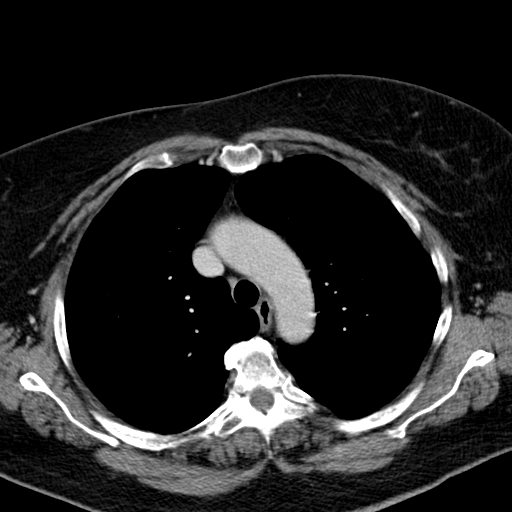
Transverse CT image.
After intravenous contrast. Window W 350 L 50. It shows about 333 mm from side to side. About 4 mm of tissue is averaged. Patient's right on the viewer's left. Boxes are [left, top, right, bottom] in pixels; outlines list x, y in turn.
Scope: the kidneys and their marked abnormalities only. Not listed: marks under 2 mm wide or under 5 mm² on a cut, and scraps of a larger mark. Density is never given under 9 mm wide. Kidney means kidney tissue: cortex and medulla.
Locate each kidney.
This slice is about 18 cm above the level of the kidneys and shows no kidney.
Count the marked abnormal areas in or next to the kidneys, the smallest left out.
None.